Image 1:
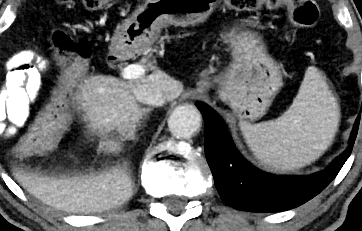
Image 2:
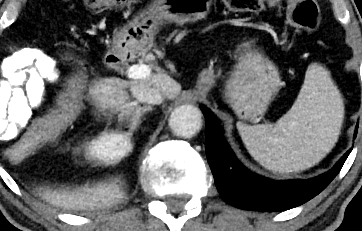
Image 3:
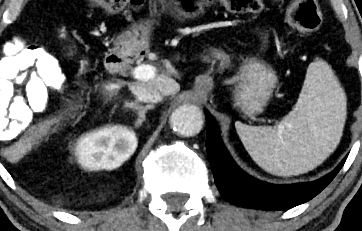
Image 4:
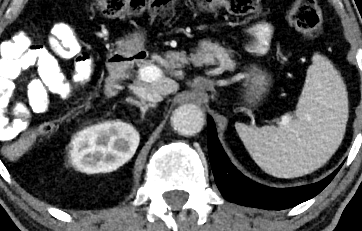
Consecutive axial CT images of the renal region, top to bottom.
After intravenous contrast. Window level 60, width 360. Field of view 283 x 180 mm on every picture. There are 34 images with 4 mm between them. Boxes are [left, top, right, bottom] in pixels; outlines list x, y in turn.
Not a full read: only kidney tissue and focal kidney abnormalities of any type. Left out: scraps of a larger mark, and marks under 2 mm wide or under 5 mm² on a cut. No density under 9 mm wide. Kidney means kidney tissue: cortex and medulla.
Right kidney: first seen on image 2. On image 2, right kidney [83, 130, 135, 167]. No lesion is marked on images 1 to 4.
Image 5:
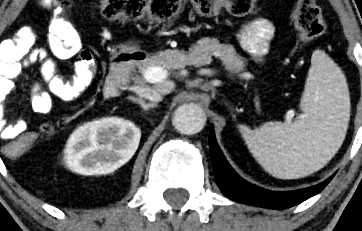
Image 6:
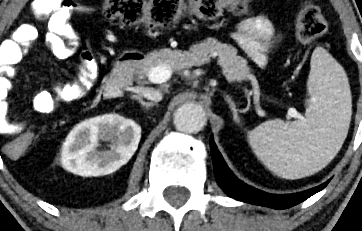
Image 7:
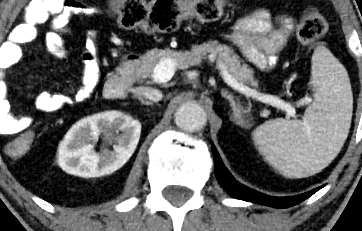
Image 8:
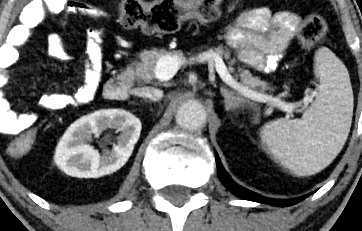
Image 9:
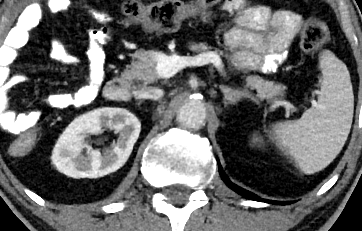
Image 6: right kidney [58, 111, 144, 179]. No lesion is marked on images 5 to 9.
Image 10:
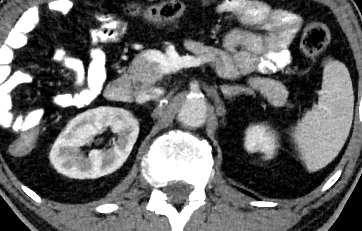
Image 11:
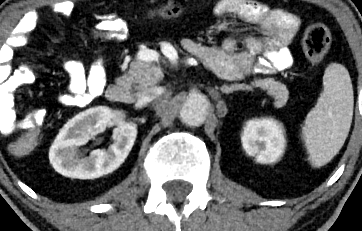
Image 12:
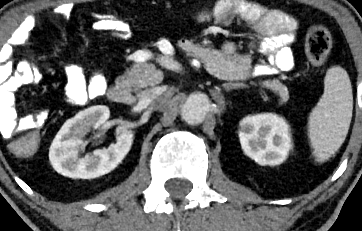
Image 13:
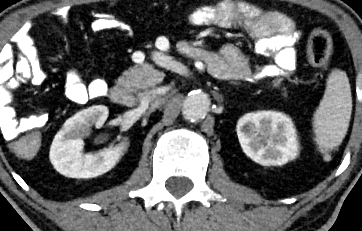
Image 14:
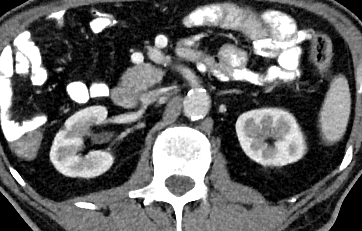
The left kidney comes into view on image 10. On image 11, right kidney [47, 103, 140, 182] and left kidney [239, 115, 288, 166]. No lesion is marked on images 10 to 14.
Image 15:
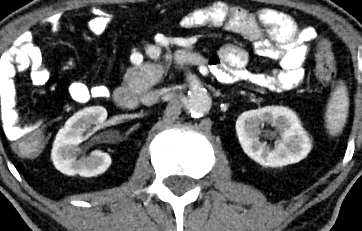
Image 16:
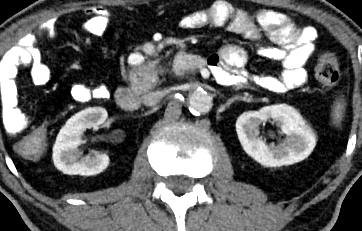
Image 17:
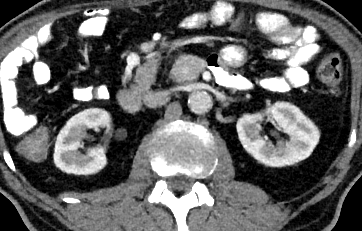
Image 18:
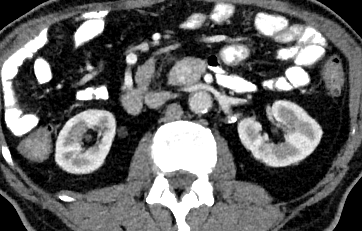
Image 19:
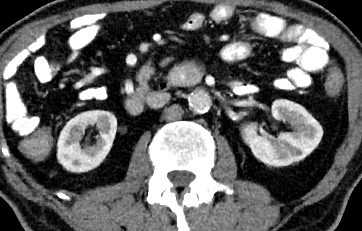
Image 16: right kidney [50, 104, 112, 178] and left kidney [234, 102, 319, 170]. Images 15 to 19: no lesion recorded.
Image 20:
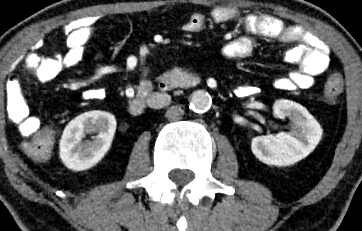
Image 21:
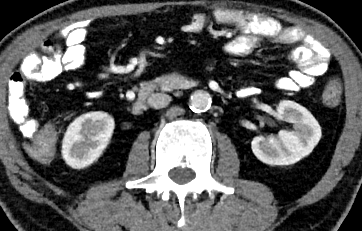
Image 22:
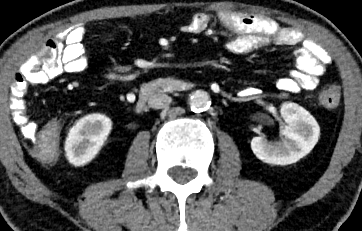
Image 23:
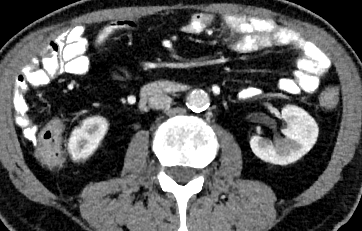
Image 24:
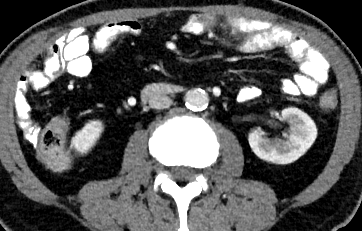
On image 21, right kidney [60, 110, 116, 169] and left kidney [249, 98, 324, 168]. Images 20 to 24: no lesion recorded. Right kidney: last seen on image 24.
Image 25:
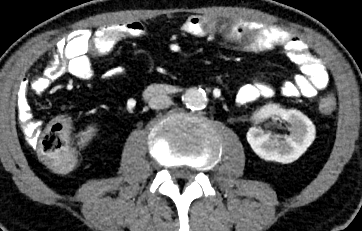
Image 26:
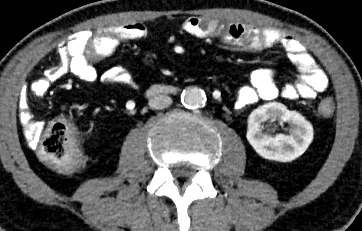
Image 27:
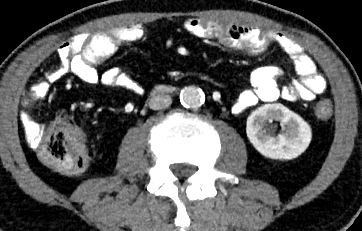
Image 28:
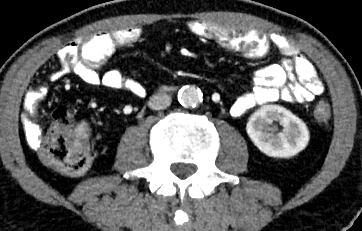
On image 27, left kidney [244, 101, 314, 163]. Images 25 to 28: no lesion recorded.
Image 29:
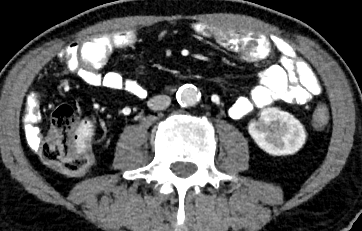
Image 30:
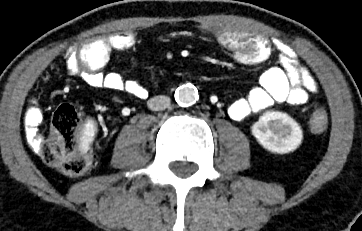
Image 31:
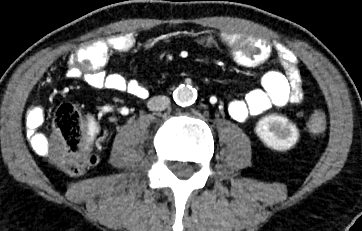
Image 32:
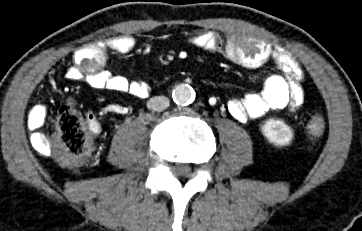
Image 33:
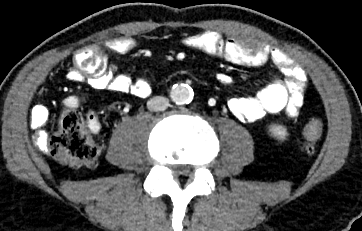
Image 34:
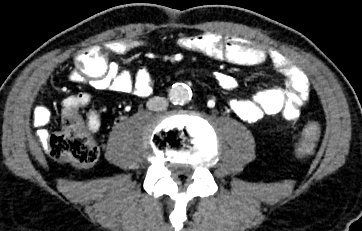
Image 33: left kidney [270, 123, 289, 141]. No lesion is marked on images 29 to 34. The left kidney ends on image 33.
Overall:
Right kidney: about 10 cm long, about 160 mL of kidney tissue, no marked lesions.
Left kidney: about 10 cm long, about 140 mL of kidney tissue, no marked lesions.